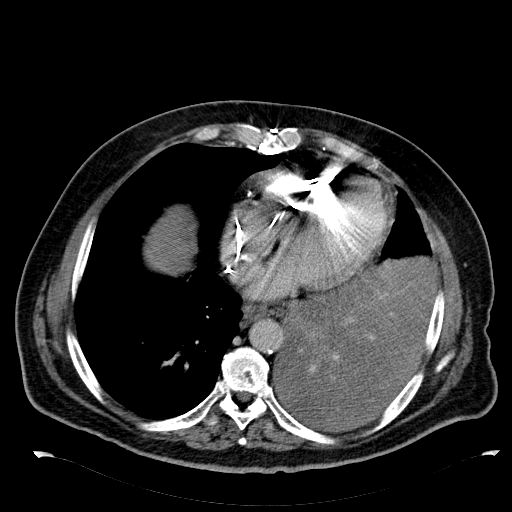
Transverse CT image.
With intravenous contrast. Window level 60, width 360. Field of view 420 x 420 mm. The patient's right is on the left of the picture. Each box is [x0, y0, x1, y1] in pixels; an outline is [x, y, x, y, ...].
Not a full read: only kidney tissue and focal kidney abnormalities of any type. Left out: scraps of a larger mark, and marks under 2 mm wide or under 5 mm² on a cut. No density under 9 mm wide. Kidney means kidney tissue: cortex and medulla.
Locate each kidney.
This slice is roughly 11 cm above the level of the kidneys and shows no kidney.
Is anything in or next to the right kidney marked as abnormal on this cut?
No.
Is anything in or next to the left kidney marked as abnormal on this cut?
No.